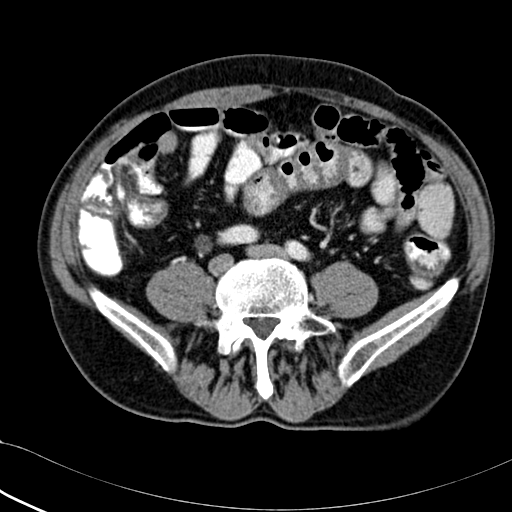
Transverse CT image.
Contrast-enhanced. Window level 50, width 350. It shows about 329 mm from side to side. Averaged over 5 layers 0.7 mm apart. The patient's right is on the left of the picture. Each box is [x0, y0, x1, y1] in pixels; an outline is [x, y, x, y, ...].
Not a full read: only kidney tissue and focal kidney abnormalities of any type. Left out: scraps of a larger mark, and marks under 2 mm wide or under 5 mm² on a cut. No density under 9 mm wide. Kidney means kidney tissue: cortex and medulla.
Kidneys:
This slice is roughly 4 cm below the level of the kidney and shows no kidney.